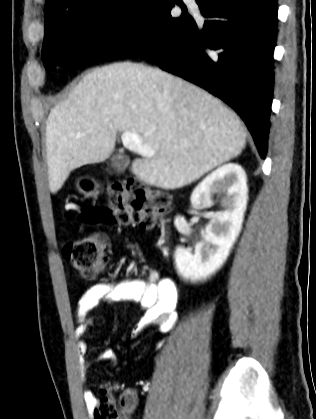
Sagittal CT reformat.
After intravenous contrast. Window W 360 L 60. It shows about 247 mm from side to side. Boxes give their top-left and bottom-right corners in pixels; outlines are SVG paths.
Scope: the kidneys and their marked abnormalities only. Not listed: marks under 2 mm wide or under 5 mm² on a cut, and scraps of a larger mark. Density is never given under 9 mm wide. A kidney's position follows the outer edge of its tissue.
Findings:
Right kidney tissue: outline M226 163H238L247 174L248 198L244 207V222L237 234L233 248L222 266L206 280L200 283H187L181 278L176 271L174 263L175 251L183 246L192 254H193L194 247L203 239L206 234L205 227L207 223L219 213L217 211H220L227 204L226 203H216L209 207L197 206L191 201L190 196L196 186L206 176L221 165Z.
The right kidney shows no marked focal abnormality here.